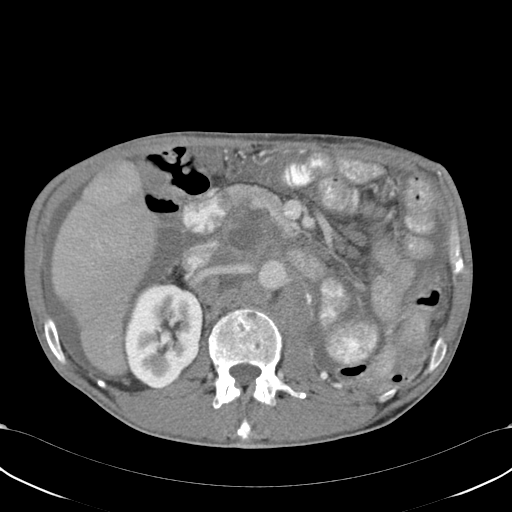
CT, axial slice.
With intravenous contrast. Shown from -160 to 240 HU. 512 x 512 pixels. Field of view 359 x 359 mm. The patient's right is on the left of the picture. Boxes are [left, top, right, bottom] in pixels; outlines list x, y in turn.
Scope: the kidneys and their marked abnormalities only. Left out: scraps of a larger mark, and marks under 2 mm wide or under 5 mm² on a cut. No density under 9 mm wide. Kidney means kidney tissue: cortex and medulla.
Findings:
The right renal parenchyma is at [124, 284, 205, 390]. The left renal fossa holds no kidney.
No lesion is recorded in the right kidney on this cut.